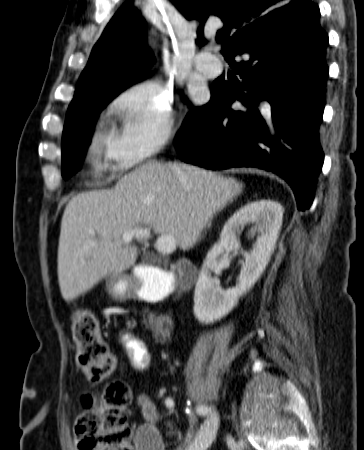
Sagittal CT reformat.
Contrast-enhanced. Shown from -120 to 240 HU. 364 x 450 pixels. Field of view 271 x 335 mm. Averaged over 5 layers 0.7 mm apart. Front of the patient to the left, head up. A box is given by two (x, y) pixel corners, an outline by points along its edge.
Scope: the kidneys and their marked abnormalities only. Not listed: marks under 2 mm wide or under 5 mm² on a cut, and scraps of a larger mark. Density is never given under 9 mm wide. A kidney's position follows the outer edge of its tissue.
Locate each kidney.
Right kidney tissue: (191, 198)-(285, 326).
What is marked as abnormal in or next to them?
No focal abnormality is marked in the right kidney on this image.